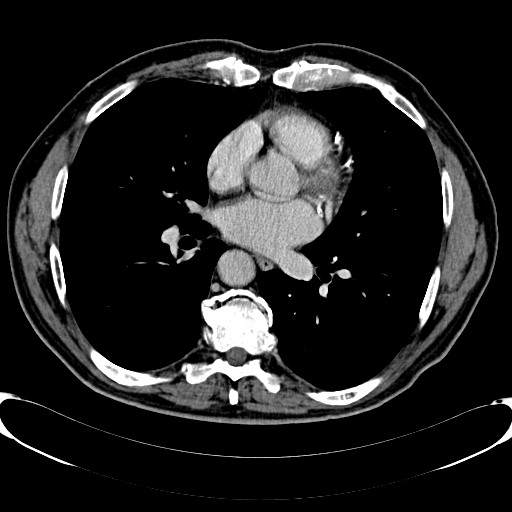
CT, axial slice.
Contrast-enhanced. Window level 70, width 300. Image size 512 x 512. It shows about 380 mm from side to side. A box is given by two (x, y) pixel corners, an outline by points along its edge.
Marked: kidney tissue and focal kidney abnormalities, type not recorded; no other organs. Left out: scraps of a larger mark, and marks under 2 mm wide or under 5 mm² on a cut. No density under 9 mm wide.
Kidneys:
No kidney is on this slice, which lies roughly 12 cm above the level of the kidneys.